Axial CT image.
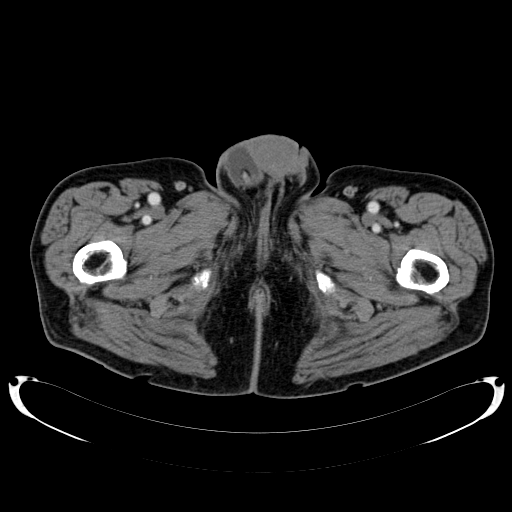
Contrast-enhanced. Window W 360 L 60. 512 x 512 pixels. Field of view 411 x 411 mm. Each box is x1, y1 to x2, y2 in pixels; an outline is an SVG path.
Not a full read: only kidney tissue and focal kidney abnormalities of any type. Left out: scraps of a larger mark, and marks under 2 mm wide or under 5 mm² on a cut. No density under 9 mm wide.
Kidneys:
The slice lies below the level of the kidneys, by roughly 23 cm; no kidney tissue is cut.